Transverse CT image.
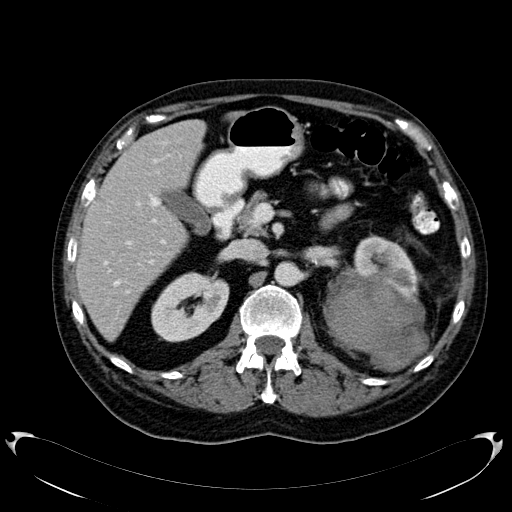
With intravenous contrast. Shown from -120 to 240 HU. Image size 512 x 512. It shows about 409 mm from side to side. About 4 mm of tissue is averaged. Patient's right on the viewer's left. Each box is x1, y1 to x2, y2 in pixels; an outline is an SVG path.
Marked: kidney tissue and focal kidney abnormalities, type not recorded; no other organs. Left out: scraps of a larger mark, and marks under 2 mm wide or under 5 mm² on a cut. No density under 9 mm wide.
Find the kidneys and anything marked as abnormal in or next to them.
Right kidney tissue: x1=149 y1=271 x2=231 y2=344. Left kidney tissue: outline M370 237L382 238L397 244L403 249L411 260L414 268L418 272L417 298L403 295L398 291V288L409 289L413 287V282L409 273L405 269L400 267H398L395 270L382 268L383 264L381 262L377 261L375 263V265L380 270L372 275L364 276L354 271V267L356 266L355 258L357 248L363 240Z.
91 by 78 mm focal abnormality of the left kidney, outline M397 267L406 269L409 272L413 281V288H399V292L404 295L417 298L424 308V325L422 326V328L427 336V351L424 354L415 357L411 361L412 363L406 367L407 368H403V370L389 372L384 371L382 369H378L375 365H373L374 363L372 357L368 351L363 349L347 348L334 337L329 329V325H327L326 323L324 315V305L325 310L326 305L328 307V306L329 295L336 281L348 271H355L365 276H368L379 270L380 268H389L394 270Z; attenuation near 50 HU, hypodense to the adjacent parenchyma (115 HU).
No focal abnormality is marked in the right kidney on this image.